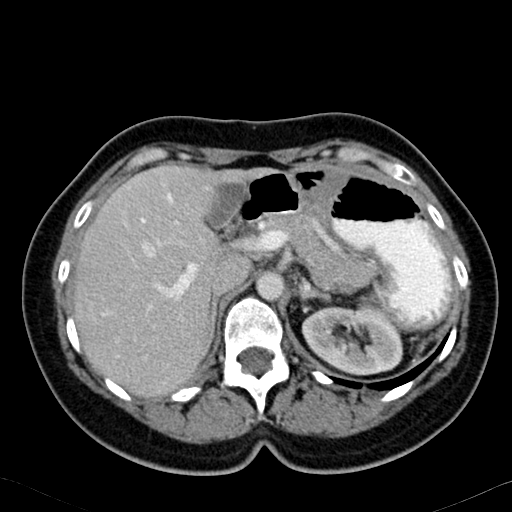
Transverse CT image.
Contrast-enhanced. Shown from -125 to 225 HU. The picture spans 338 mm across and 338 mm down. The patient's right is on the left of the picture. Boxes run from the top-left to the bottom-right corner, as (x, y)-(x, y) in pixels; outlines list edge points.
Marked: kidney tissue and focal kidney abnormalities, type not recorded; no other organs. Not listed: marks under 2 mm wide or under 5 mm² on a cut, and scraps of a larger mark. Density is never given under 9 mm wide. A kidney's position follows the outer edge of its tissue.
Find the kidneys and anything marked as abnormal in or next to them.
The right kidney is not seen on this cut. The left renal parenchyma is at (300, 302)-(405, 377).
The left kidney shows no marked lesion here.